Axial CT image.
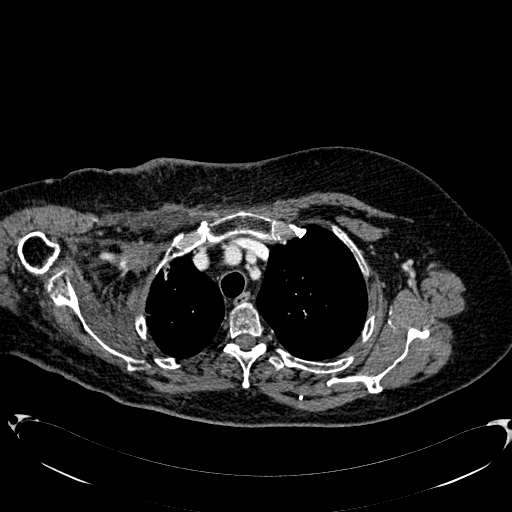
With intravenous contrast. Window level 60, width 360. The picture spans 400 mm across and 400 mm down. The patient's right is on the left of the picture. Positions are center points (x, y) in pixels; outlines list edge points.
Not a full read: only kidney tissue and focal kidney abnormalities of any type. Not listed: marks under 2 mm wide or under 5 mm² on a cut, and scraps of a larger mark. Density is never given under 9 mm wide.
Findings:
The slice lies above the level of the kidneys, by roughly 21 cm; no kidney tissue is cut.